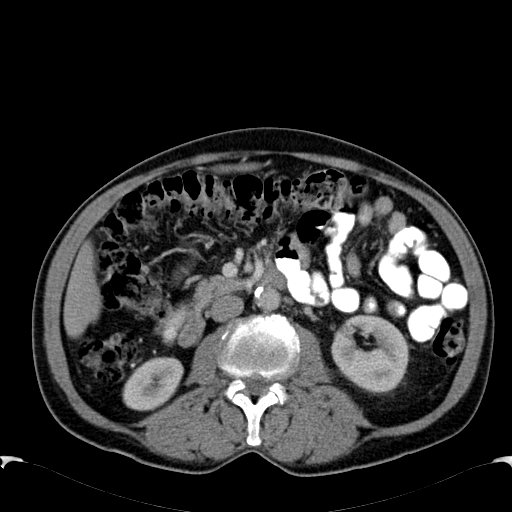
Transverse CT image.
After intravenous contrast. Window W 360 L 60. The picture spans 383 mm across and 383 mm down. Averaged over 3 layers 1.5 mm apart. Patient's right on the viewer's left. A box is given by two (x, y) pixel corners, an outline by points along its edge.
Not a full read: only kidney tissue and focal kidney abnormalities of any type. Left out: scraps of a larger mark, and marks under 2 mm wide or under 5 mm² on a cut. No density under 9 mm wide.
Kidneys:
Right kidney (122, 356)-(185, 413), at the level of its lower third. Left kidney tissue: (330, 314)-(410, 393).
No abnormality is recorded in either kidney on this cut.